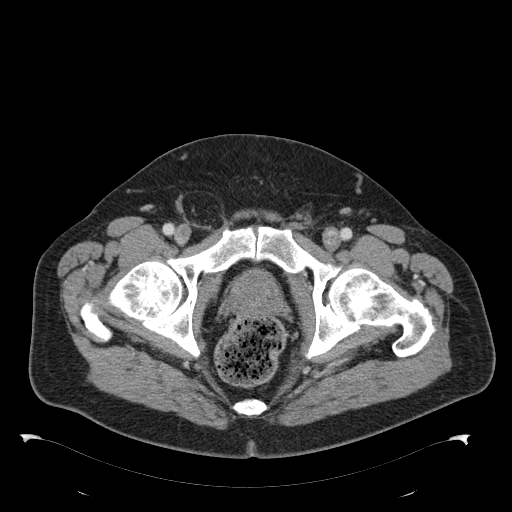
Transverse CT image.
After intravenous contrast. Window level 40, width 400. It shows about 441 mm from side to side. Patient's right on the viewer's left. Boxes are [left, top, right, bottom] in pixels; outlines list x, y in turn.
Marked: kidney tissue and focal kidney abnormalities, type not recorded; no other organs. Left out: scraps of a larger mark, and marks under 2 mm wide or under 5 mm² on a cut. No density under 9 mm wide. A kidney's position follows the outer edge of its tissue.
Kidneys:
This slice is roughly 19 cm below the level of the kidneys and shows no kidney.